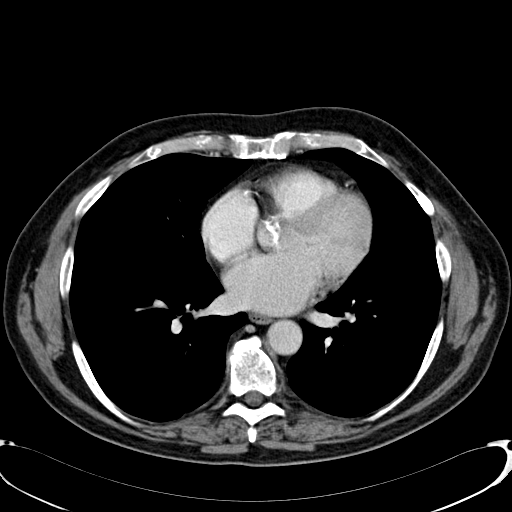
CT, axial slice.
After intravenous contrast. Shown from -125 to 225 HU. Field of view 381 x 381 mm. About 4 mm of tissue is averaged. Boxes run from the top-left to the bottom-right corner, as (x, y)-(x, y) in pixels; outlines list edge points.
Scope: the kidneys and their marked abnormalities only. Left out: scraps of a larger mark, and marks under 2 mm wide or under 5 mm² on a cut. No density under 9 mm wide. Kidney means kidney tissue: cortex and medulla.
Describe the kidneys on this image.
This slice is roughly 13 cm above the level of the kidneys and shows no kidney.